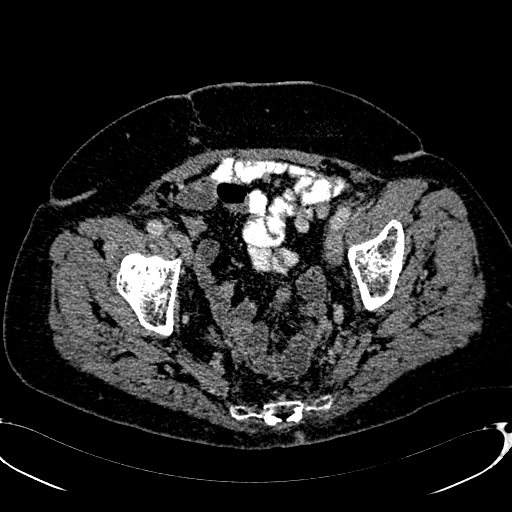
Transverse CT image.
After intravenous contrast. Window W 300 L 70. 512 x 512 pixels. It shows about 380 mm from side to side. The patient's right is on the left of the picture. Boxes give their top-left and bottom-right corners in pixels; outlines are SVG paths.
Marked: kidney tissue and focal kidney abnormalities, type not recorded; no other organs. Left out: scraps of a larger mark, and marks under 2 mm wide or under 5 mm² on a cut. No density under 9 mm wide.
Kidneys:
No kidney is on this slice, which lies roughly 9 cm below the level of the kidneys.